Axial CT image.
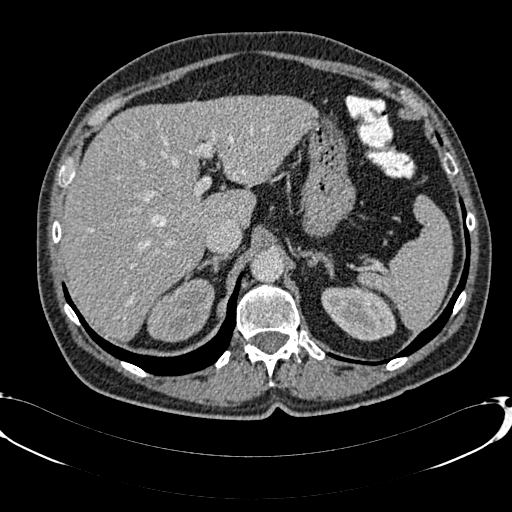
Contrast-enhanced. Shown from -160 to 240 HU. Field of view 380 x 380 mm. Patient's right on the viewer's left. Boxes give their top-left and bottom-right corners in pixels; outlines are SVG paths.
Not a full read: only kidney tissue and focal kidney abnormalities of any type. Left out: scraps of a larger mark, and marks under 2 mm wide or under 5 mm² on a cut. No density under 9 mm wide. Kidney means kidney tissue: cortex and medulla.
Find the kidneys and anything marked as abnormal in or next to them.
The right renal parenchyma is at x1=146 y1=278 x2=216 y2=343; the slice crosses its upper pole. Left kidney x1=320 y1=286 x2=397 y2=343, cut through its upper pole.
No focal lesion is recorded in either kidney on this cut.